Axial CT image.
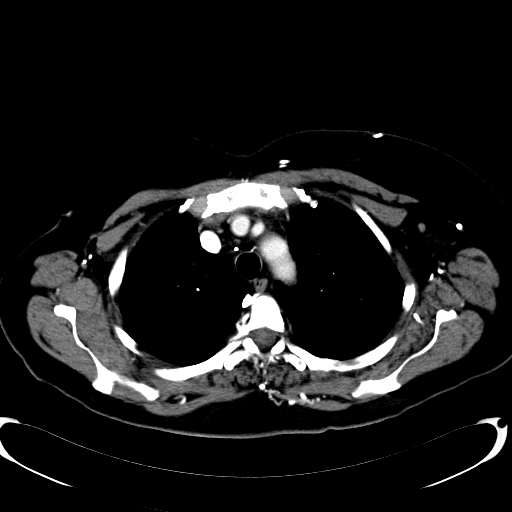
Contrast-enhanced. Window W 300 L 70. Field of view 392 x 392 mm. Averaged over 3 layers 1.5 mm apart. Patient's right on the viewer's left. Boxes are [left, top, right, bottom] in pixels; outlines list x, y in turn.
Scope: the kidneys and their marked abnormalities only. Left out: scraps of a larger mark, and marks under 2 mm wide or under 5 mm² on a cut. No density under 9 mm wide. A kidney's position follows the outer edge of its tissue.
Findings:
The slice lies above the level of the kidneys, by about 24 cm; no kidney tissue is cut.